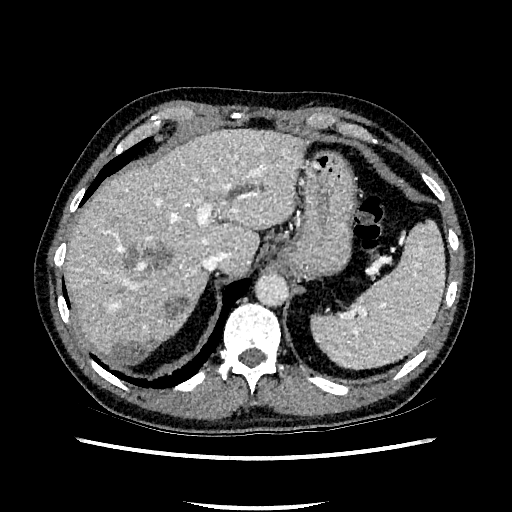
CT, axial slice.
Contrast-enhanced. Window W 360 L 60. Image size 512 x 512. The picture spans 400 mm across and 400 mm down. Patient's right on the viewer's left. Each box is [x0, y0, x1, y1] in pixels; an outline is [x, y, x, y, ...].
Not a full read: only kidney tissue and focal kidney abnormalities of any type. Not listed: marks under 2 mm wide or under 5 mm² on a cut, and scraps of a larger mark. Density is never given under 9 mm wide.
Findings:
No kidney is on this slice, which lies roughly 3 cm above the level of the kidneys.